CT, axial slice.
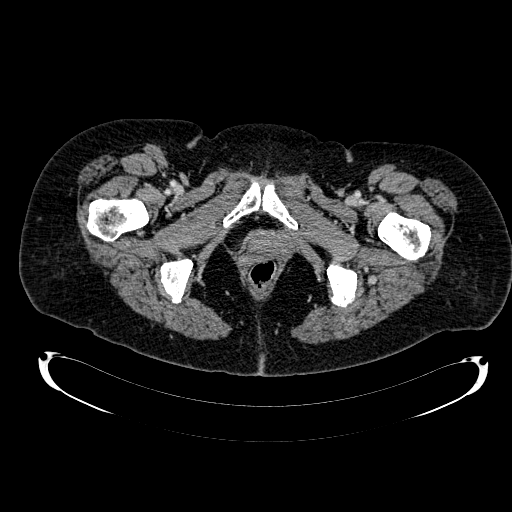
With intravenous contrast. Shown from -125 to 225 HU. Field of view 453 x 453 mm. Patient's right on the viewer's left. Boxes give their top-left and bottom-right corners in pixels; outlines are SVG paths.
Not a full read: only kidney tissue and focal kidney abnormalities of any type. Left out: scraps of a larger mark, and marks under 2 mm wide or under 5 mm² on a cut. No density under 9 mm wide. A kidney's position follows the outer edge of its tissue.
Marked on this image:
This slice is roughly 19 cm below the level of the kidneys and shows no kidney.